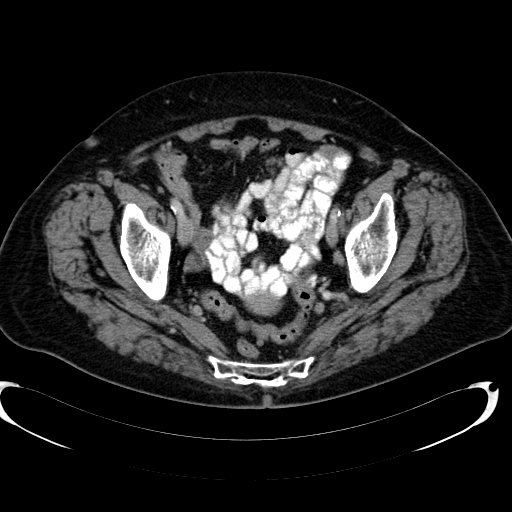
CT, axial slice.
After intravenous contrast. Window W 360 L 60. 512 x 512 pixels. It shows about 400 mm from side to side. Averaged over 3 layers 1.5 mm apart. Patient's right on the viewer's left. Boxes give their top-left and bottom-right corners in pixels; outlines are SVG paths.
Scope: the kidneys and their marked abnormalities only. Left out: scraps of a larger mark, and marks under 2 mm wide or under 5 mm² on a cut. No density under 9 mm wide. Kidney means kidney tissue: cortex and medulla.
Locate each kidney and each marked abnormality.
This slice is about 10 cm below the level of the kidneys and shows no kidney.